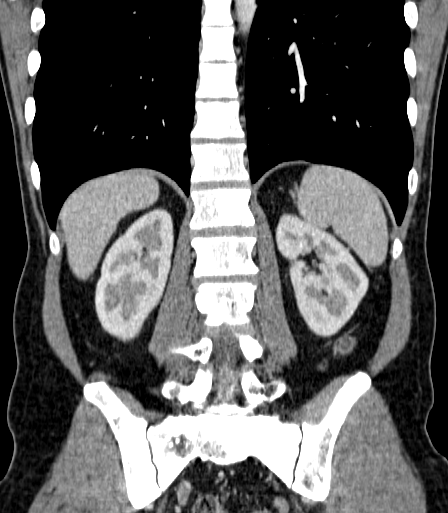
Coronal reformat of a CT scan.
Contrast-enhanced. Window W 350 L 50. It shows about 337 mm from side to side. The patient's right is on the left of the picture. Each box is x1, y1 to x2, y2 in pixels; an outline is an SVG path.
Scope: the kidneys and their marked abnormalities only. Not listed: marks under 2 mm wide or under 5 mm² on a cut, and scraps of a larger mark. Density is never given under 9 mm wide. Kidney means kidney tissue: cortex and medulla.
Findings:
Right kidney tissue: x1=93 y1=207 x2=176 y2=345. Left kidney tissue: x1=274 y1=213 x2=370 y2=339.
No abnormality is recorded in either kidney on this cut.